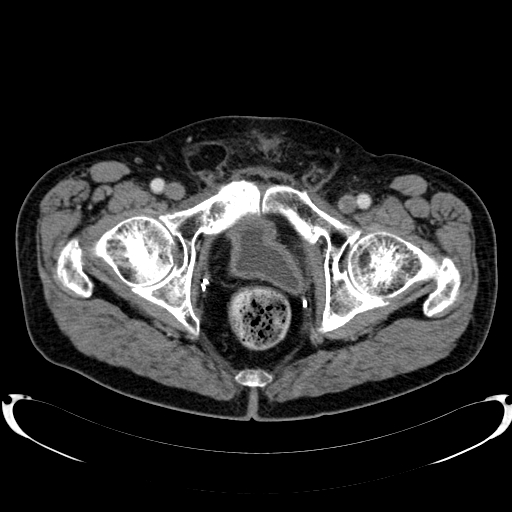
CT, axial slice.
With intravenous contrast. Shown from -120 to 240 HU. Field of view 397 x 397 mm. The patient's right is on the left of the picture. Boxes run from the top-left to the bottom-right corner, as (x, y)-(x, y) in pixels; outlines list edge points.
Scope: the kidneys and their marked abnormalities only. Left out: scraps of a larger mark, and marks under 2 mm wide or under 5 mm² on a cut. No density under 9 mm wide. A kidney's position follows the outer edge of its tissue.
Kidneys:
The slice lies below the level of the kidneys, by about 17 cm; no kidney tissue is cut.